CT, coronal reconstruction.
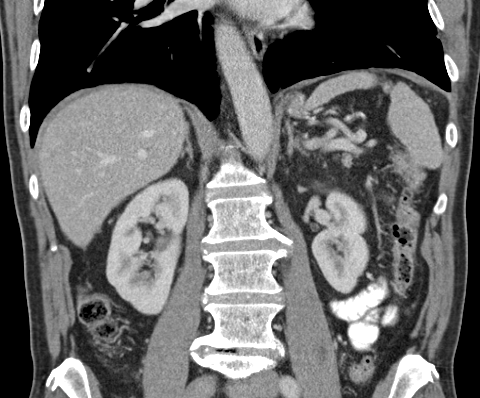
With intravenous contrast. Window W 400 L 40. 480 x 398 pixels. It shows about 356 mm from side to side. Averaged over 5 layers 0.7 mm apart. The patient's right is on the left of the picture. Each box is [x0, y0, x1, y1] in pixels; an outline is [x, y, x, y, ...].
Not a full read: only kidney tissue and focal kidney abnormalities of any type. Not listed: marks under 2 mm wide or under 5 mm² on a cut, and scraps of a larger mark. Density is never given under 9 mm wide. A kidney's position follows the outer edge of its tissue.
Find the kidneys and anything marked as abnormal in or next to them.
Right kidney tissue: [104, 176, 191, 317]. The left renal parenchyma is at [309, 188, 370, 295].
No focal abnormality is marked in either kidney on this image.